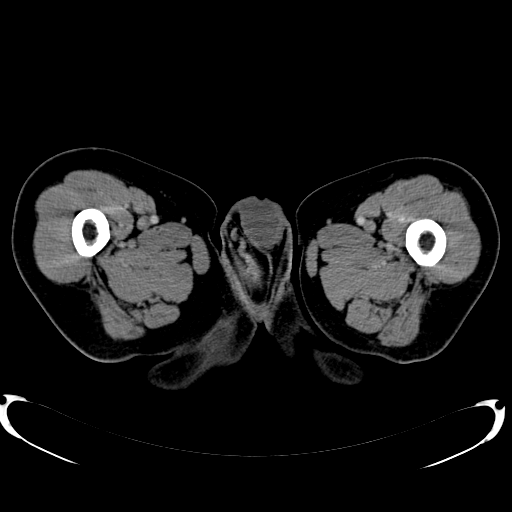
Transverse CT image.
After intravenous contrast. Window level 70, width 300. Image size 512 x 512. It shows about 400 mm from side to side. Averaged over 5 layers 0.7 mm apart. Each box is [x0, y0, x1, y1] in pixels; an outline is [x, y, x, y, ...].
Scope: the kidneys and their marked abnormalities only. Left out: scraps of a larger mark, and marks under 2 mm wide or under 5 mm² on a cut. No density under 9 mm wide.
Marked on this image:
No kidney is on this slice, which lies roughly 28 cm below the level of the kidneys.